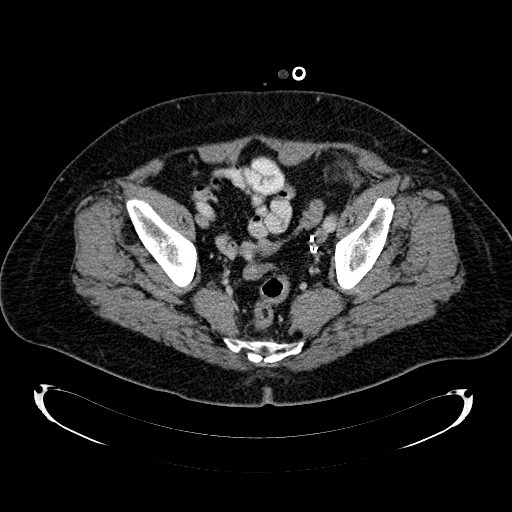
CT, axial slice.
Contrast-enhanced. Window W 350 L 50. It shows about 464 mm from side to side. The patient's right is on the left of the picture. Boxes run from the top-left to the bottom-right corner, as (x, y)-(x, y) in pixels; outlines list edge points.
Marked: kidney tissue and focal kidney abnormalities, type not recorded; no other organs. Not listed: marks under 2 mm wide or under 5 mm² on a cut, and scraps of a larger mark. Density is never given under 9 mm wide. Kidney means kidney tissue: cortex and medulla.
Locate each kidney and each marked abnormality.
This slice is roughly 14 cm below the level of the kidneys and shows no kidney.